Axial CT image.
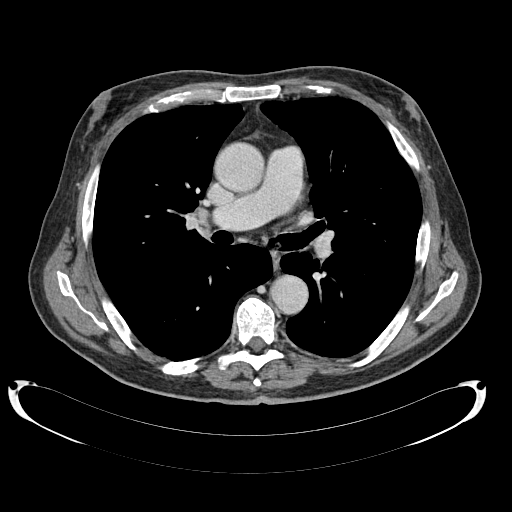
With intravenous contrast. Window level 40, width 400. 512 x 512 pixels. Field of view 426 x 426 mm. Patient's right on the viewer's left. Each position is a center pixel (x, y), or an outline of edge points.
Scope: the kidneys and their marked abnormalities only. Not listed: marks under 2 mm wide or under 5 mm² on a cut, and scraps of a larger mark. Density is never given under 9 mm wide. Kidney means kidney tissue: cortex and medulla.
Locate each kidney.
The slice lies above the level of the kidneys, by roughly 14 cm; no kidney tissue is cut.
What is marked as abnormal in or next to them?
None.